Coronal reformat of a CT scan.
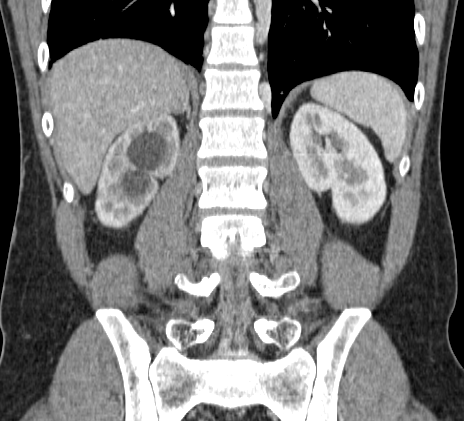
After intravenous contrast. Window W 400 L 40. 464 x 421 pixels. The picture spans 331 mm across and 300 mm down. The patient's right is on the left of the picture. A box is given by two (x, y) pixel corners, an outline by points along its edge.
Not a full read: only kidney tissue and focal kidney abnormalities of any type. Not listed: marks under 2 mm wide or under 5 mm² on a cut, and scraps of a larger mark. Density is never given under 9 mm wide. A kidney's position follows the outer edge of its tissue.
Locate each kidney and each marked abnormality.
Right kidney (94, 114)-(181, 229). The left renal parenchyma is at (289, 99)-(388, 225).
No focal abnormality is recorded in either kidney on this cut.